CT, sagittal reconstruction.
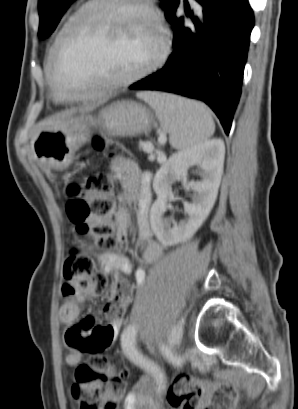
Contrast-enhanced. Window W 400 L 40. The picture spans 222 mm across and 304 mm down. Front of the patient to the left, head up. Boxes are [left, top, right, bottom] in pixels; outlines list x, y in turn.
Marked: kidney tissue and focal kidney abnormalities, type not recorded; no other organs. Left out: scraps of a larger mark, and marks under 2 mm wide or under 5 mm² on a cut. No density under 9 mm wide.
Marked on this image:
Left kidney tissue: outline [213, 138, 221, 139, 225, 145, 225, 159, 223, 171, 214, 205, 207, 219, 191, 238, 171, 246, 167, 249, 163, 247, 157, 238, 150, 222, 151, 206, 157, 197, 153, 187, 153, 178, 161, 165, 177, 151].
No focal abnormality is marked in the left kidney on this image.